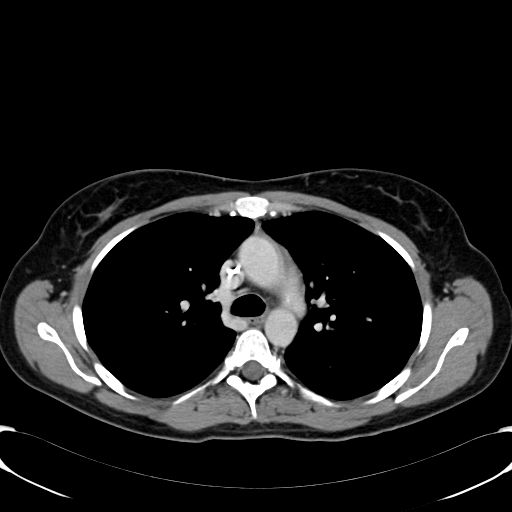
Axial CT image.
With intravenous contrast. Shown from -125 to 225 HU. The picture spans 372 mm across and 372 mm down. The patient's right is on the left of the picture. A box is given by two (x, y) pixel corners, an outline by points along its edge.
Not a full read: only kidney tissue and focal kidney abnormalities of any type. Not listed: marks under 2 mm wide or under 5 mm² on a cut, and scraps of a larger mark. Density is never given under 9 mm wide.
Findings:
This slice is roughly 14 cm above the level of the kidneys and shows no kidney.